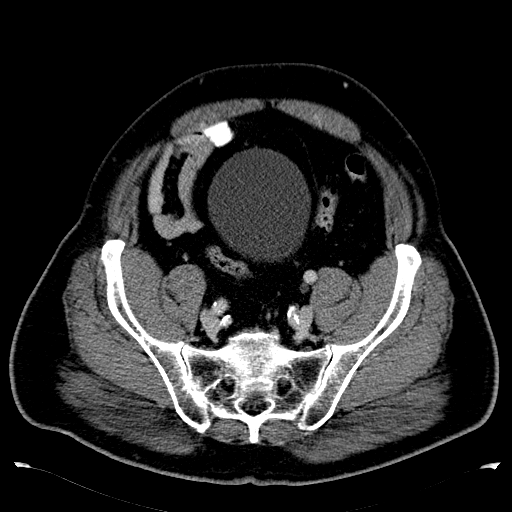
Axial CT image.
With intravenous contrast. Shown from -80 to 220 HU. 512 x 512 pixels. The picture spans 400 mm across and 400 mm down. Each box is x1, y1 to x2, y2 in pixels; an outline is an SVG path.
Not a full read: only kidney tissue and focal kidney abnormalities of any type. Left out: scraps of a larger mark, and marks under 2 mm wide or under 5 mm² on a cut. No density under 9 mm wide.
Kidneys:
The slice lies below the level of the kidneys, by roughly 10 cm; no kidney tissue is cut.